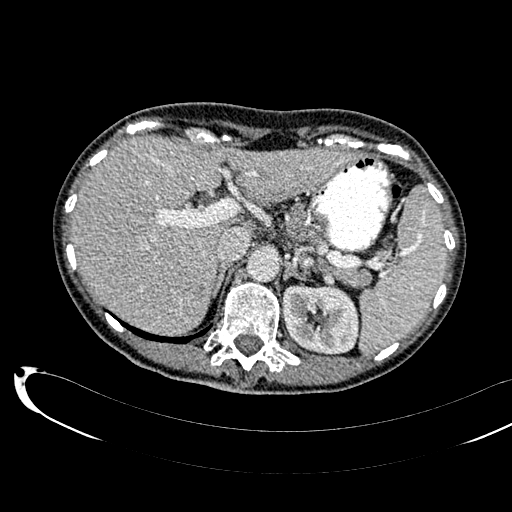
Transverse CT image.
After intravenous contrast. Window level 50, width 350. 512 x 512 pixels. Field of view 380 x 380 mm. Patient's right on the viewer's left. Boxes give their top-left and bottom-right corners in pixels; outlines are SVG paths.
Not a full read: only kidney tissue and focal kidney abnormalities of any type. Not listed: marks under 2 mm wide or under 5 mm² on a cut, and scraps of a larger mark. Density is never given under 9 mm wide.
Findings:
The right kidney is not seen on this cut. Left kidney tissue: x1=281 y1=284 x2=362 y2=356.
The left kidney shows no marked focal lesion here.